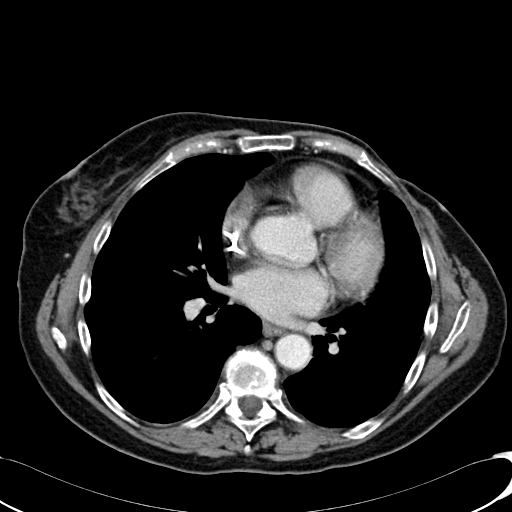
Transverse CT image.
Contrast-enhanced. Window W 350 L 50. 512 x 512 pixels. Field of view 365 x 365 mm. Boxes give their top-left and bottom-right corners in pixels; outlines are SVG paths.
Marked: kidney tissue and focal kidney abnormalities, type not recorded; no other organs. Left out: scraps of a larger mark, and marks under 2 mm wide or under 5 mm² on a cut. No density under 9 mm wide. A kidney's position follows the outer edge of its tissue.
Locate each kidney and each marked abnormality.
No kidney is on this slice, which lies about 9 cm above the level of the kidneys.